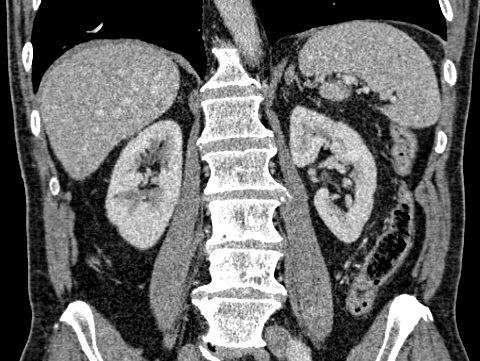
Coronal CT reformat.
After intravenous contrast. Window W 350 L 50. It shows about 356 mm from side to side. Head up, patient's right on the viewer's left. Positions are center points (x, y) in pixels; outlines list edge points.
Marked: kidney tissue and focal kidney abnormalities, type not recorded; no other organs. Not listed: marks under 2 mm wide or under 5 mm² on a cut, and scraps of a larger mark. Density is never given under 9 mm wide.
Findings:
Right kidney tissue: outline (160, 120) (175, 121) (179, 124) (179, 129) (181, 132) (183, 165) (181, 190) (178, 195) (179, 202) (171, 216) (170, 221) (164, 229) (163, 234) (154, 246) (149, 248) (138, 248) (131, 245) (119, 234) (112, 221) (107, 215) (106, 195) (110, 186) (110, 180) (116, 162) (128, 145) (141, 132). Left kidney tissue: outline (295, 105) (302, 105) (320, 115) (324, 115) (345, 124) (360, 136) (375, 159) (375, 164) (377, 166) (377, 188) (374, 193) (374, 206) (367, 219) (361, 236) (354, 243) (346, 243) (324, 224) (322, 219) (317, 214) (317, 207) (314, 201) (315, 195) (319, 191) (319, 189) (328, 189) (330, 200) (336, 207) (343, 209) (346, 212) (350, 209) (353, 205) (354, 198) (356, 195) (356, 193) (352, 189) (357, 182) (351, 171) (354, 167) (336, 158) (326, 147) (324, 147) (319, 151) (313, 162) (306, 167) (301, 167) (293, 161) (290, 146) (290, 119).
No lesion is recorded in either kidney on this cut.